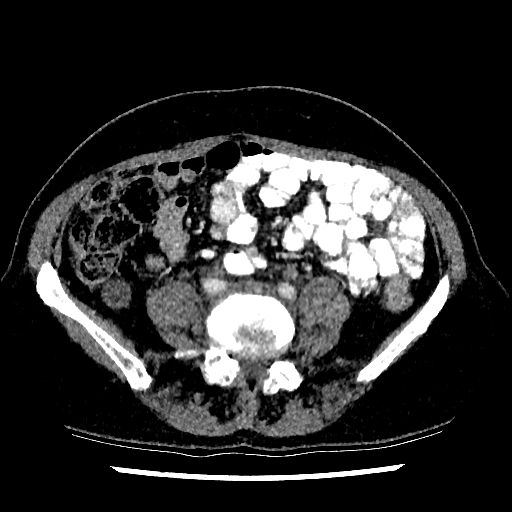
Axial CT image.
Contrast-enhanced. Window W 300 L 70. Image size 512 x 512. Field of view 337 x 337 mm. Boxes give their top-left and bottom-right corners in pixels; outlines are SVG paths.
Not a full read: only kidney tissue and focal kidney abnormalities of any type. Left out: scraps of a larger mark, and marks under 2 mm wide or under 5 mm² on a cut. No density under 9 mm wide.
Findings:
No kidney is on this slice, which lies roughly 3 cm below the level of the kidneys.